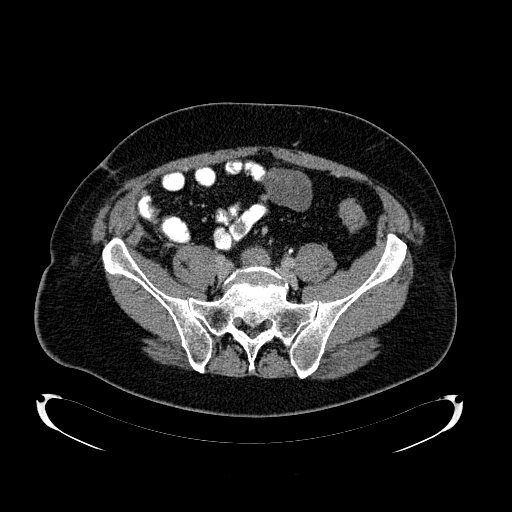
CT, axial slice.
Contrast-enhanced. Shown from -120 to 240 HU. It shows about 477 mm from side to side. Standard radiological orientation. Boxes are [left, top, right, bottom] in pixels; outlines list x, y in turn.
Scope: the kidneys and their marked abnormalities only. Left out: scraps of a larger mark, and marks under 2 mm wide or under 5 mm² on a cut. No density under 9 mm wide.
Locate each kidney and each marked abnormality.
No kidney is on this slice, which lies about 10 cm below the level of the kidneys.